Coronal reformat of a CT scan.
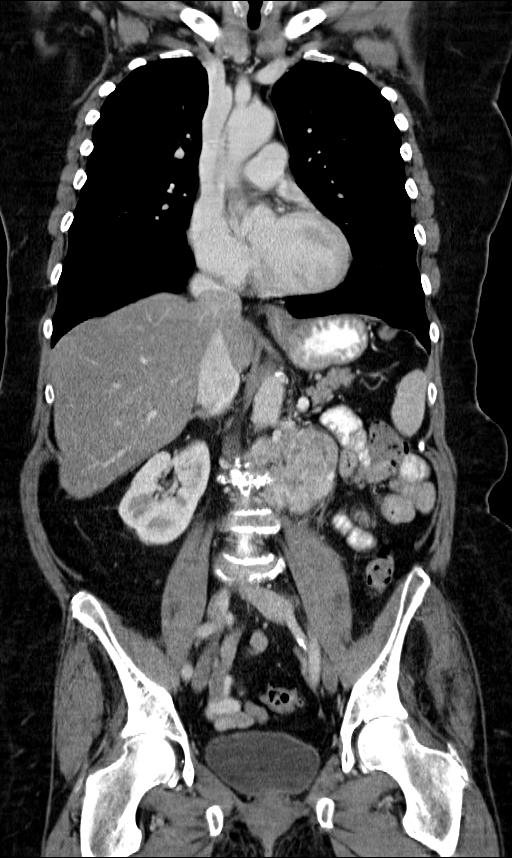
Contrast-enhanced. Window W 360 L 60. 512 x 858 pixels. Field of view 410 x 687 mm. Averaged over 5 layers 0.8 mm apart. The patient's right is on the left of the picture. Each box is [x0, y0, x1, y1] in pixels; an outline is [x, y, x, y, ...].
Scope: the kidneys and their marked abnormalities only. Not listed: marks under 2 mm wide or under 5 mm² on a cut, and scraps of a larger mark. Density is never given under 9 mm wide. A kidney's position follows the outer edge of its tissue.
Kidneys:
Right kidney [118, 441, 212, 545]. There is no left kidney.
No abnormality is recorded in the right kidney on this cut.